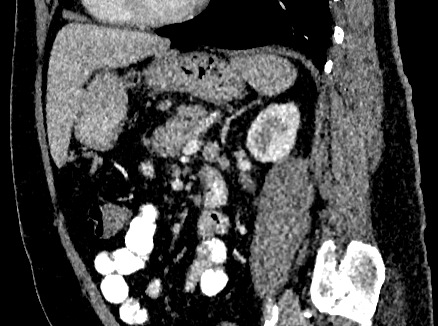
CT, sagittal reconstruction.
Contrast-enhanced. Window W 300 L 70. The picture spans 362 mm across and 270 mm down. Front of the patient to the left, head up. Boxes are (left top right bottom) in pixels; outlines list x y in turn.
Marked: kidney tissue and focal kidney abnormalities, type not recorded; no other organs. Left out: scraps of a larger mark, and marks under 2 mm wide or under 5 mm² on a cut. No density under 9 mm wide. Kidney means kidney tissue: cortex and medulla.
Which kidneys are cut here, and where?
Left kidney (245 101 302 164).
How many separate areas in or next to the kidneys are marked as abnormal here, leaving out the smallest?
None.
No focal abnormality is marked in the left kidney on this image.